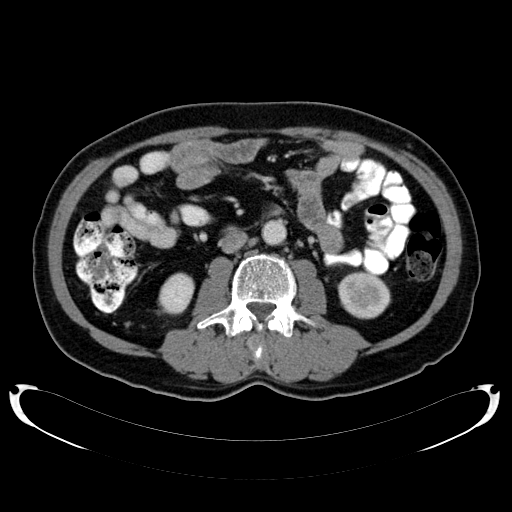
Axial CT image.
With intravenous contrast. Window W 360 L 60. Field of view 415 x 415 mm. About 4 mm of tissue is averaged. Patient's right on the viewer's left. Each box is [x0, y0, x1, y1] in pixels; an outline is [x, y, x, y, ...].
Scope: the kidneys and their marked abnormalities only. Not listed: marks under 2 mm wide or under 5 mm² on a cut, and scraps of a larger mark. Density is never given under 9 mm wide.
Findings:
Right kidney tissue: outline [176, 274, 184, 274, 189, 276, 192, 280, 192, 283, 194, 284, 194, 291, 192, 292, 188, 306, 185, 308, 183, 312, 169, 312, 167, 308, 160, 303, 160, 289, 171, 276], at the level of its lower pole. Left kidney tissue: outline [354, 273, 364, 273, 374, 276, 375, 278, 379, 278, 384, 281, 385, 284, 389, 287, 391, 301, 389, 306, 385, 309, 385, 311, 381, 313, 379, 316, 374, 318, 355, 317, 345, 310, 342, 305, 341, 298, 339, 297, 338, 286, 345, 276], cut through its lower pole.
No focal abnormality is recorded in either kidney on this cut.